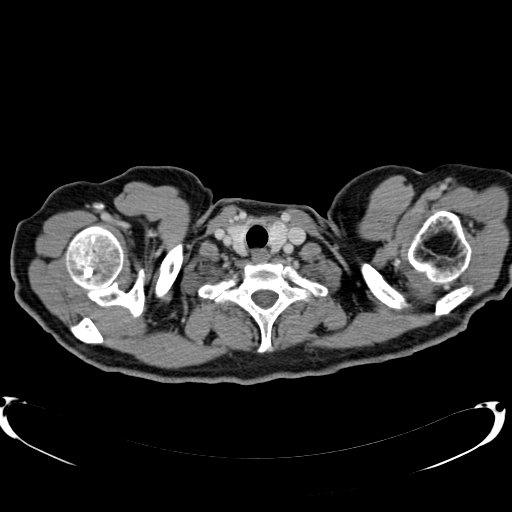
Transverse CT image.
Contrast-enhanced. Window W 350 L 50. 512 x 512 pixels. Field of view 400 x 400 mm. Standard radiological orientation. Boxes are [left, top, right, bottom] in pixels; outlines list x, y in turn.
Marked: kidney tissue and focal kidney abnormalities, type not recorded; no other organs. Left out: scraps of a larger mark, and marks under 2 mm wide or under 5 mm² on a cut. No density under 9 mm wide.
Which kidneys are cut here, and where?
This slice is roughly 24 cm above the level of the kidneys and shows no kidney.
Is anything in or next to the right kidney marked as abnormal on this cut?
No.
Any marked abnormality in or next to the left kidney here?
No.